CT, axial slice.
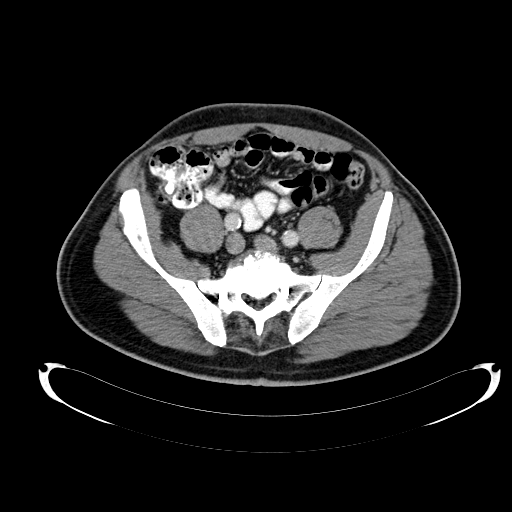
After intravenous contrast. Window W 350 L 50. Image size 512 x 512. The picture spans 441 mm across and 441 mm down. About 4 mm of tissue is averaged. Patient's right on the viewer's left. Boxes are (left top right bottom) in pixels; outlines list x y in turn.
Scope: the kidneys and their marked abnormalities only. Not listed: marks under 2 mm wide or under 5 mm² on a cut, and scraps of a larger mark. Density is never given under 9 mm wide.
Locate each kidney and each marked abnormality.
No kidney is on this slice, which lies roughly 8 cm below the level of the kidneys.